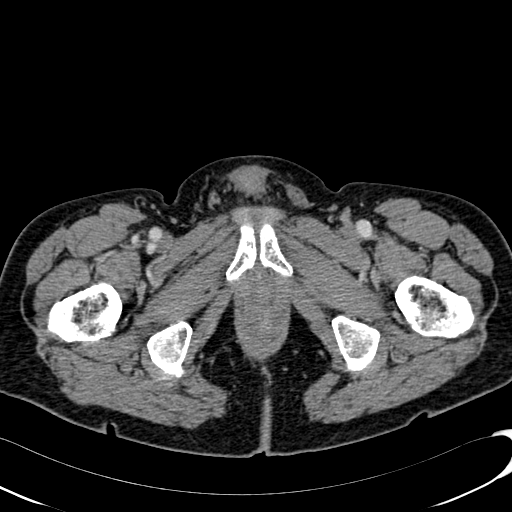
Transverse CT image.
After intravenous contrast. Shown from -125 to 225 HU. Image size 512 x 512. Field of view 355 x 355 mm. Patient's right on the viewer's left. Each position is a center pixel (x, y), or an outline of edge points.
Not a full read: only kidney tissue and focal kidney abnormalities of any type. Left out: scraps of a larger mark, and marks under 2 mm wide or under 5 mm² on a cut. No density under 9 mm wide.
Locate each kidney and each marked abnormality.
This slice is roughly 20 cm below the level of the kidneys and shows no kidney.